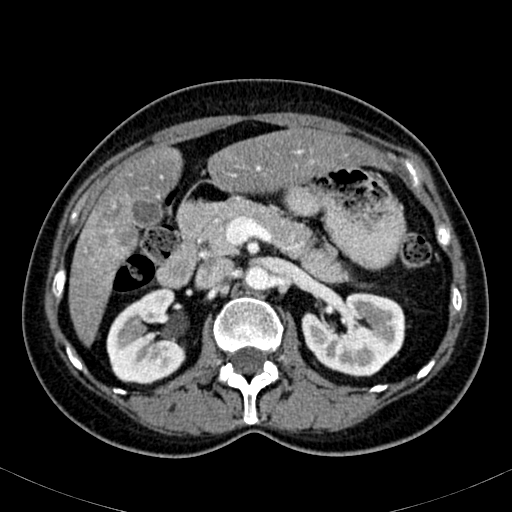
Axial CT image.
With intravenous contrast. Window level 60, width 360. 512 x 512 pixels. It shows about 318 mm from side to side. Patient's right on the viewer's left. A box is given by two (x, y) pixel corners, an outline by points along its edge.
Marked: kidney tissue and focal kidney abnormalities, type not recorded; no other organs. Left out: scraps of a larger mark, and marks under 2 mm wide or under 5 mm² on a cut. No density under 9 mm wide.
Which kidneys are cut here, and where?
Right kidney (105, 287)-(187, 385), at the level of its mid portion. The left renal parenchyma is at (300, 291)-(407, 378), at the level of its mid portion.
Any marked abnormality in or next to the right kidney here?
No. The right kidney shows no marked lesion here.
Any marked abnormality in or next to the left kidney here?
No. No focal abnormality is marked in the left kidney on this image.